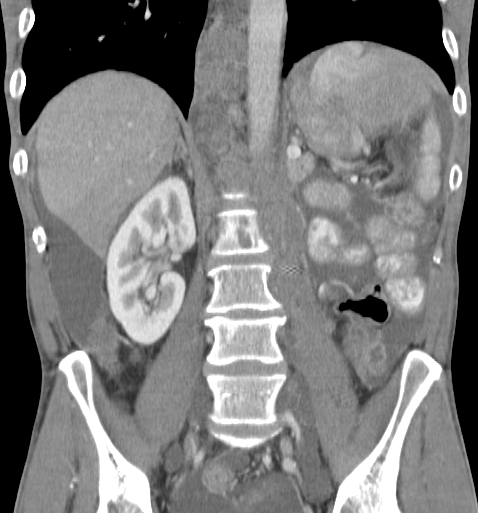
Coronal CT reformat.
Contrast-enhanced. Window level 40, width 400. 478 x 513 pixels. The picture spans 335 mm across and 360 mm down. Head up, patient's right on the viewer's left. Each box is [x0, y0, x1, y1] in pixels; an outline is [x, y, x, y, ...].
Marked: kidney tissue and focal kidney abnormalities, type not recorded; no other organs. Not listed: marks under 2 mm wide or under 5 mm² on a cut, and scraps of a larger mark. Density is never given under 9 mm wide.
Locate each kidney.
Right kidney tissue: outline [172, 178, 181, 179, 186, 184, 187, 191, 189, 193, 190, 206, 192, 209, 192, 217, 195, 222, 195, 240, 192, 246, 181, 250, 176, 240, 170, 239, 167, 236, 163, 244, 157, 246, 154, 250, 150, 252, 153, 253, 153, 256, 149, 258, 150, 266, 148, 276, 151, 282, 158, 282, 162, 275, 167, 271, 176, 272, 180, 274, 185, 281, 185, 293, 179, 311, 162, 337, 149, 346, 140, 346, 126, 332, 119, 322, 113, 312, 110, 303, 109, 290, 106, 281, 108, 272, 107, 262, 109, 248, 119, 228, 125, 221, 136, 203, 156, 184, 159, 184, 167, 179]. There is no left kidney.
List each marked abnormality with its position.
No focal abnormality is marked in the right kidney on this image.